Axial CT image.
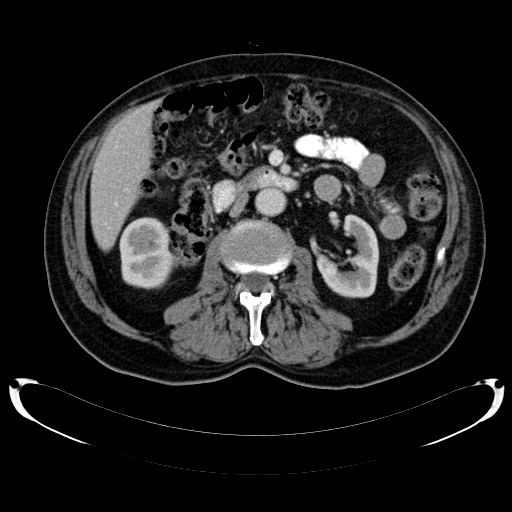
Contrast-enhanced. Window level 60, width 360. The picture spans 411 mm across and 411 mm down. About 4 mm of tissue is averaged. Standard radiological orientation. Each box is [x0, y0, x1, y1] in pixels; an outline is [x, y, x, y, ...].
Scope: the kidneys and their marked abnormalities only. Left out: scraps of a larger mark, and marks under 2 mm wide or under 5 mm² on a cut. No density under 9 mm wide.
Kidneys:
Right kidney tissue: outline [139, 218, 157, 218, 162, 222, 169, 236, 169, 251, 175, 256, 174, 267, 172, 268, 165, 283, 159, 287, 133, 287, 126, 283, 122, 277, 122, 260, 119, 248, 120, 240, 125, 229, 132, 222]. Left kidney tissue: outline [349, 215, 365, 220, 373, 229, 378, 241, 379, 258, 376, 287, 373, 294, 364, 298, 347, 297, 335, 293, 328, 287, 317, 267, 317, 260, 321, 256, 335, 264, 340, 271, 355, 271, 357, 269, 358, 266, 355, 263, 355, 257, 360, 252, 360, 244, 358, 238, 355, 235, 347, 232, 344, 228, 344, 220], at the level of its mid portion.
No focal abnormality is marked in either kidney on this image.